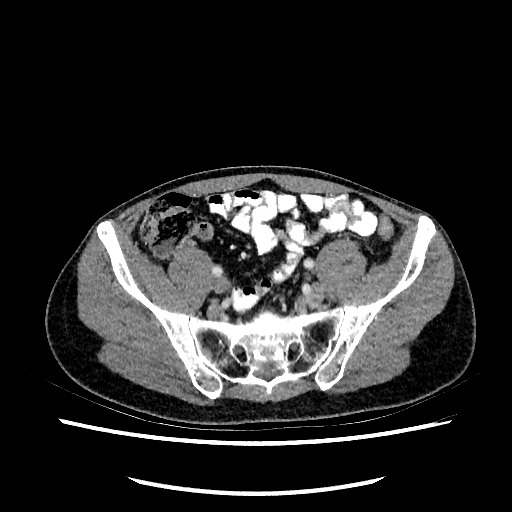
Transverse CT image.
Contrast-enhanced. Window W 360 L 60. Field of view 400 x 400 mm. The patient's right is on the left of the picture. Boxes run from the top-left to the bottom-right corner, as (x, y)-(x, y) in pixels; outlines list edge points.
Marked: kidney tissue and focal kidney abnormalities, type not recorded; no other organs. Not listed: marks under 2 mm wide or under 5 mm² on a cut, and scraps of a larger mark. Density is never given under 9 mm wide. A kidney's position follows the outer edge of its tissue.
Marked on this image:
No kidney is on this slice, which lies about 10 cm below the level of the kidneys.